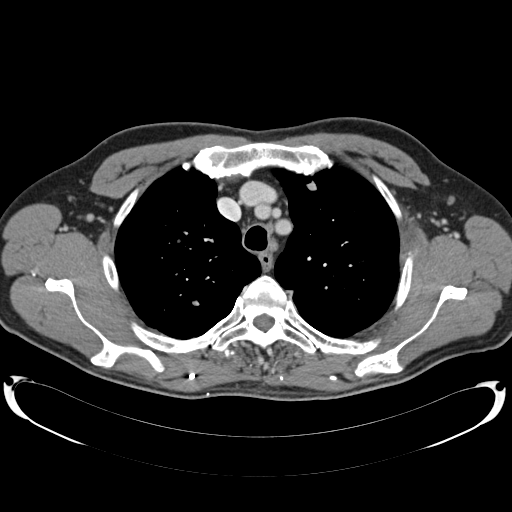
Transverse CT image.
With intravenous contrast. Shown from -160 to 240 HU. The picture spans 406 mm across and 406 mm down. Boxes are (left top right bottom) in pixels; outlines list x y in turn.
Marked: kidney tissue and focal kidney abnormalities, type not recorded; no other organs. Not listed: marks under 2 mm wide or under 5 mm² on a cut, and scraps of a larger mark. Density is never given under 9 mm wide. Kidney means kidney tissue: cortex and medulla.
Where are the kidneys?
No kidney is on this slice, which lies about 24 cm above the level of the kidneys.
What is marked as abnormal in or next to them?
None.